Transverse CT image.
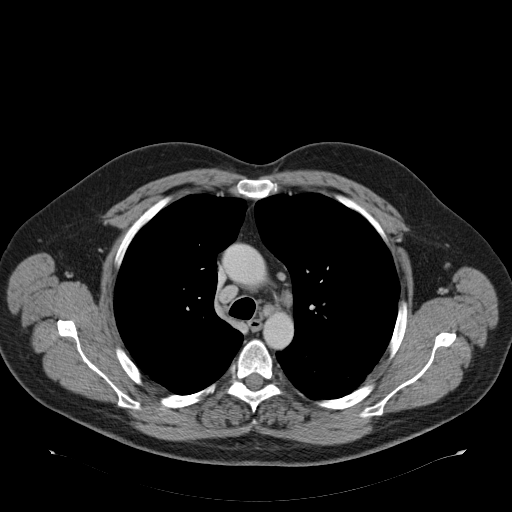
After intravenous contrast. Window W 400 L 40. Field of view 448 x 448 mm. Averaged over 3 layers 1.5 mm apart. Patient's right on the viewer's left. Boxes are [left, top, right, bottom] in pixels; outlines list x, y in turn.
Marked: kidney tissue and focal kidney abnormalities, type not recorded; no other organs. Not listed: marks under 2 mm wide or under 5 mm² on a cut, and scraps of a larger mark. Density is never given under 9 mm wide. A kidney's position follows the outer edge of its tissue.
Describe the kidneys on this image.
No kidney is on this slice, which lies about 20 cm above the level of the kidneys.